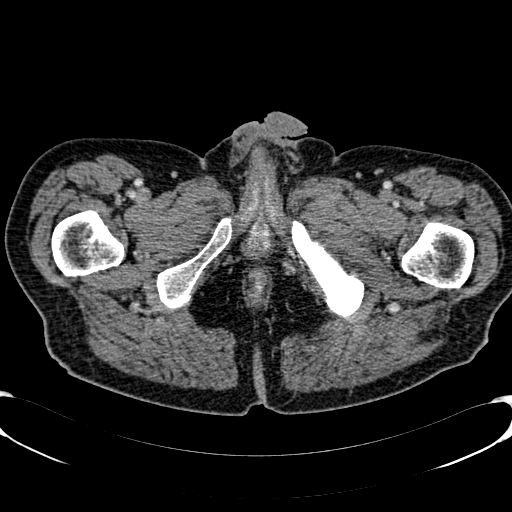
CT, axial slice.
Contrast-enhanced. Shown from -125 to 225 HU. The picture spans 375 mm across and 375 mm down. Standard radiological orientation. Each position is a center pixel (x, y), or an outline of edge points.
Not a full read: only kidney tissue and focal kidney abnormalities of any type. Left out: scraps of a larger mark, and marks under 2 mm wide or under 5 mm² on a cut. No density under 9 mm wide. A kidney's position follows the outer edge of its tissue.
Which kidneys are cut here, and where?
The slice lies below the level of the kidneys, by about 23 cm; no kidney tissue is cut.
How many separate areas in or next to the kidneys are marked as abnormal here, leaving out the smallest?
None.